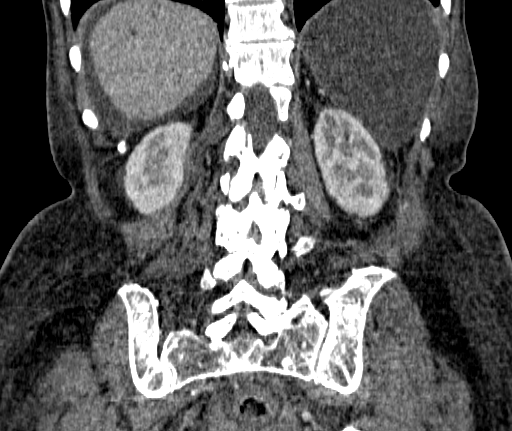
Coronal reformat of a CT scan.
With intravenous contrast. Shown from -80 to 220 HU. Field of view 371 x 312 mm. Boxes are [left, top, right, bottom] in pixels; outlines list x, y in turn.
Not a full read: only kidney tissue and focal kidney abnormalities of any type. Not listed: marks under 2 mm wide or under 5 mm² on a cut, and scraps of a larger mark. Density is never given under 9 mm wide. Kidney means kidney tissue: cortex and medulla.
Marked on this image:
The right renal parenchyma is at [121, 120, 194, 219]. Left kidney tissue: [313, 108, 391, 219].
No focal abnormality is marked in either kidney on this image.